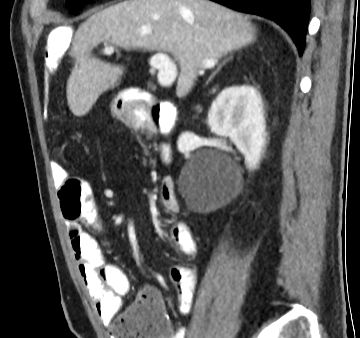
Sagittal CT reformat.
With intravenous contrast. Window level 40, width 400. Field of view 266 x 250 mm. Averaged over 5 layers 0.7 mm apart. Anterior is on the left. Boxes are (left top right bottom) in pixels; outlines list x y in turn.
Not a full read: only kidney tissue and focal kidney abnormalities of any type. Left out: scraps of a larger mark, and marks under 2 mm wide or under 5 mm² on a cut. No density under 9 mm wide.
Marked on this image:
Right kidney (206 83 268 171).